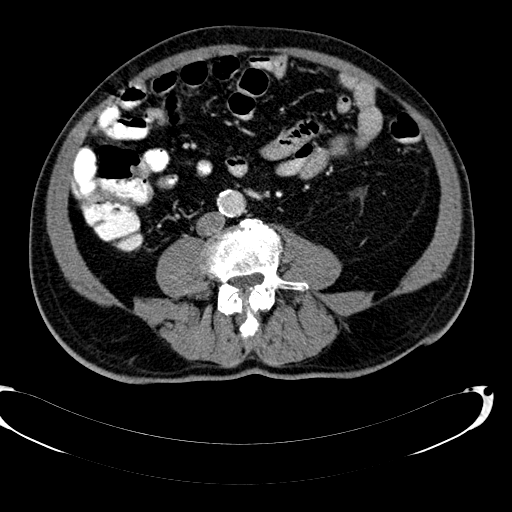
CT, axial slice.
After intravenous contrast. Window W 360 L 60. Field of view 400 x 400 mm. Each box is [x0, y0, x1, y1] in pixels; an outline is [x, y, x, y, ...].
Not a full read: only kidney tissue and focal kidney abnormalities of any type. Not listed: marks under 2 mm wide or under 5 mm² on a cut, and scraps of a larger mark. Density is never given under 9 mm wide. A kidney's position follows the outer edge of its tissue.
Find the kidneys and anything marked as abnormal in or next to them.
No kidney is on this slice, which lies less than 3 cm below the level of the kidney.